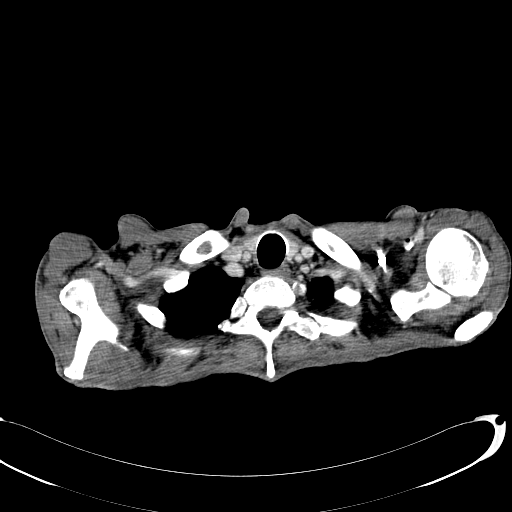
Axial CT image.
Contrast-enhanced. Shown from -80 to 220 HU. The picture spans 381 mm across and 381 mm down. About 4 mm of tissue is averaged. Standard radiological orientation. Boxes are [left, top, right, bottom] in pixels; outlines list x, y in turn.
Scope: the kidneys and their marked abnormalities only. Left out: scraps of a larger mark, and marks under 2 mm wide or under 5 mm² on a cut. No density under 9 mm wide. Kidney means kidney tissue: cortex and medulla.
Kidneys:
This slice is about 32 cm above the level of the kidney and shows no kidney.